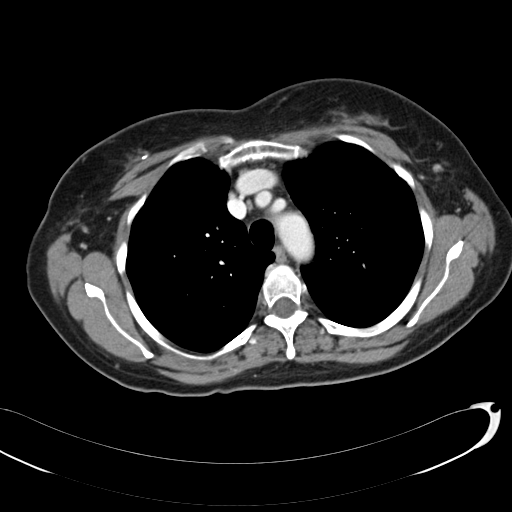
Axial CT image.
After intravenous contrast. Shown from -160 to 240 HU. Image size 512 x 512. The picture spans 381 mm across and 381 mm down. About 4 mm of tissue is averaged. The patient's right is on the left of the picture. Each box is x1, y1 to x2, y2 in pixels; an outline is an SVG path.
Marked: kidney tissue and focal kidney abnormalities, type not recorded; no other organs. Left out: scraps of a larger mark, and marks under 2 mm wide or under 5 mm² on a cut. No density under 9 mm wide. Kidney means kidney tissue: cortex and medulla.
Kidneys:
This slice is about 21 cm above the level of the kidneys and shows no kidney.